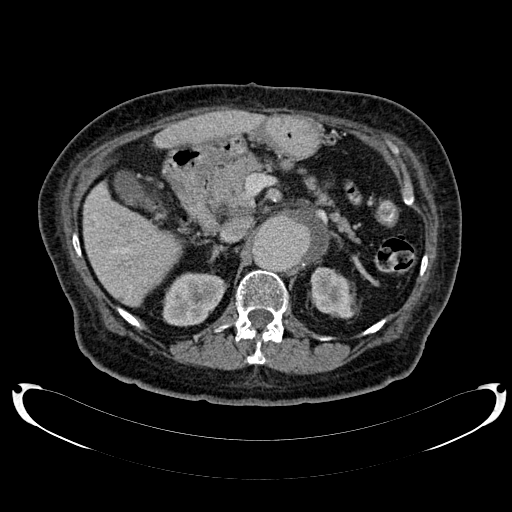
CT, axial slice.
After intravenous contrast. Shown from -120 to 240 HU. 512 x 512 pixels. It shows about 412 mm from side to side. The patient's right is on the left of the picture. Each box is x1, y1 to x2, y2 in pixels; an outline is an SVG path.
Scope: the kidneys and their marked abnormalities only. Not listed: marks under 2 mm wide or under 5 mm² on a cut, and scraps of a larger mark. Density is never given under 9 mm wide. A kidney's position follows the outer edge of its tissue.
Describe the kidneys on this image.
The right renal parenchyma is at x1=161 y1=270 x2=227 y2=328; the slice crosses its upper third. The left renal parenchyma is at x1=309 y1=265 x2=359 y2=320, at the level of its upper third.
The right kidney has a lesion of 6 x 4 mm, posteromedial part, at x1=206 y1=308 x2=215 y2=316. Lesion of the right kidney, medial part, 6 x 5 mm, at x1=222 y1=281 x2=231 y2=290.
The left kidney shows no marked lesion here.
Summary: two marked lesions.